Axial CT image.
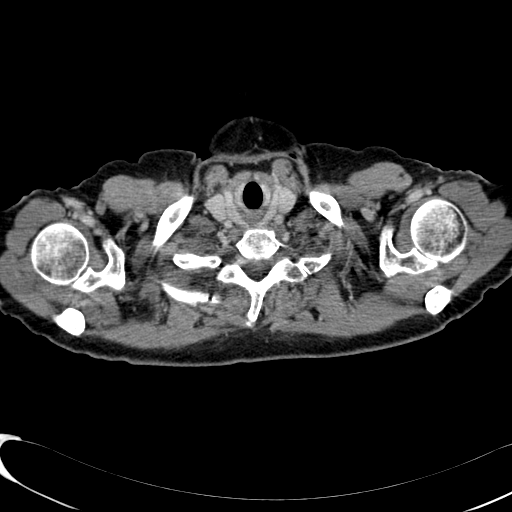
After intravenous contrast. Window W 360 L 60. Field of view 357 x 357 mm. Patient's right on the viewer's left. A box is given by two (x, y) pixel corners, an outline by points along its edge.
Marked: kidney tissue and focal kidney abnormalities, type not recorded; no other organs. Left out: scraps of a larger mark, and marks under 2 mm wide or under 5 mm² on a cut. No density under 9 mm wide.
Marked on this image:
This slice is about 26 cm above the level of the kidneys and shows no kidney.